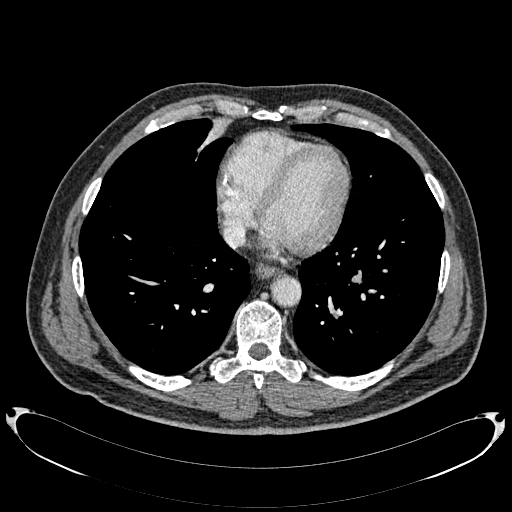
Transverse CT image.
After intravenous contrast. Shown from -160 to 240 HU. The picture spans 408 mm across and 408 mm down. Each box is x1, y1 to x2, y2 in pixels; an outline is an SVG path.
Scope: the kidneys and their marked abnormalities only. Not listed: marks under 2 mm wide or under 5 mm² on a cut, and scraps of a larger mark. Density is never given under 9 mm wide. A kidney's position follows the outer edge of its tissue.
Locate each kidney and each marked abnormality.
The slice lies above the level of the kidneys, by about 12 cm; no kidney tissue is cut.